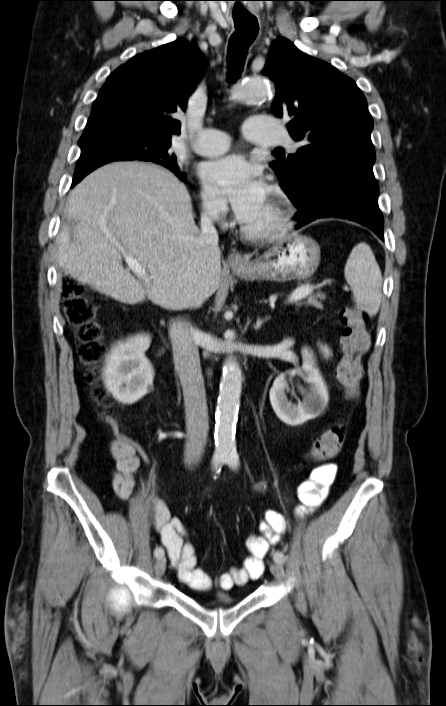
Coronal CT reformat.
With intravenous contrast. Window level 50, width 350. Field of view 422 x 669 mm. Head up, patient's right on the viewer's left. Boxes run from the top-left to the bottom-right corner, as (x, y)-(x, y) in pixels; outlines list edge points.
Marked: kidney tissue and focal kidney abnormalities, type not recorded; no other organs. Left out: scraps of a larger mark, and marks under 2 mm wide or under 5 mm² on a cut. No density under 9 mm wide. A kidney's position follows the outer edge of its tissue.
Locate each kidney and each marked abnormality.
Right kidney tissue: outline (138, 334) (147, 334) (150, 336) (149, 347) (144, 352) (143, 354) (149, 363) (153, 366) (154, 379) (153, 384) (147, 388) (148, 393) (144, 397) (134, 404) (125, 405) (119, 403) (105, 388) (103, 381) (104, 363) (106, 355) (116, 343) (130, 336) (135, 336). Left kidney tissue: outline (304, 347) (308, 347) (314, 354) (315, 362) (327, 386) (328, 401) (325, 402) (318, 397) (312, 398) (309, 402) (309, 406) (312, 412) (316, 416) (301, 426) (288, 426) (276, 415) (271, 404) (270, 391) (275, 378) (283, 374) (286, 376) (288, 382) (287, 396) (290, 399) (296, 402) (303, 396) (303, 388) (310, 382) (310, 380) (302, 372) (302, 350).
The right kidney has a lesion of 8 by 7 mm, medial lower third, at (146, 384)-(155, 394). Lesion of the left kidney, lateral lower third, 19 by 16 mm, at (308, 396)-(328, 416); mean about 30 HU, darker than the nearby kidney tissue (about 70 HU).